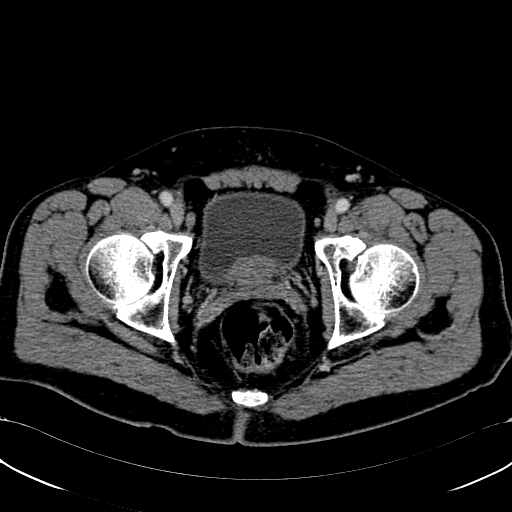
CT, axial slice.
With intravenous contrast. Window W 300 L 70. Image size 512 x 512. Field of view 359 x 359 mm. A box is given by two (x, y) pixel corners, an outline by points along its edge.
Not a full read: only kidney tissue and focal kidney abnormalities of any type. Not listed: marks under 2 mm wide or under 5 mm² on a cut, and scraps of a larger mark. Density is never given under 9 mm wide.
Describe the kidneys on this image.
The slice lies below the level of the kidneys, by about 15 cm; no kidney tissue is cut.